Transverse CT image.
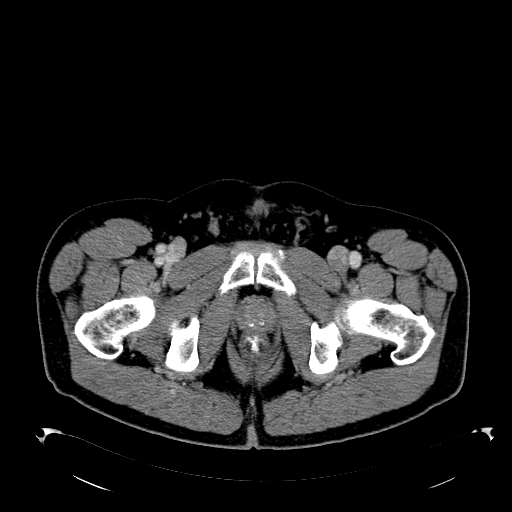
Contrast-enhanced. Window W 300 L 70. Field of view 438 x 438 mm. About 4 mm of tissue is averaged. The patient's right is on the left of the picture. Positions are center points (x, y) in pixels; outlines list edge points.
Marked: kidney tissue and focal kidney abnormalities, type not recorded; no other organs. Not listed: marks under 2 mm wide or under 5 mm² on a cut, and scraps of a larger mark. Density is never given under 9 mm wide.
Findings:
The slice lies below the level of the kidneys, by roughly 19 cm; no kidney tissue is cut.